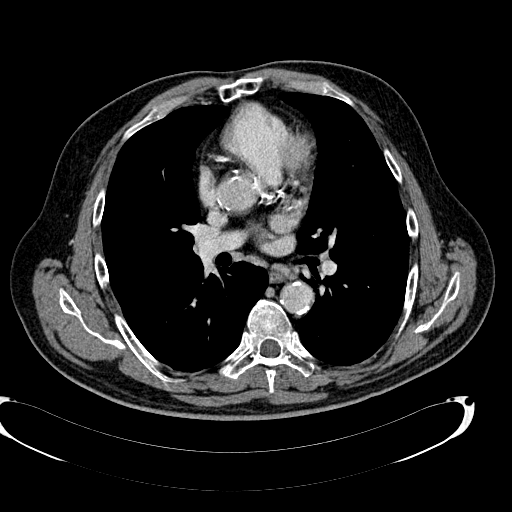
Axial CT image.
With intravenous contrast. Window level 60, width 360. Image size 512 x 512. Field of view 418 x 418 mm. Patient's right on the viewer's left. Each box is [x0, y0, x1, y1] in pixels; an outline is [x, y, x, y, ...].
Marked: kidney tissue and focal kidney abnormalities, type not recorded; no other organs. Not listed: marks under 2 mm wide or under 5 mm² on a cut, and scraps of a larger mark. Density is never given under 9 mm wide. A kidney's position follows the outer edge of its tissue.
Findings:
The slice lies above the level of the kidneys, by about 15 cm; no kidney tissue is cut.